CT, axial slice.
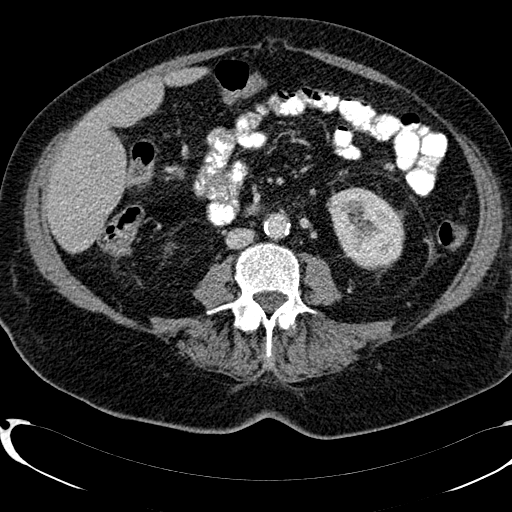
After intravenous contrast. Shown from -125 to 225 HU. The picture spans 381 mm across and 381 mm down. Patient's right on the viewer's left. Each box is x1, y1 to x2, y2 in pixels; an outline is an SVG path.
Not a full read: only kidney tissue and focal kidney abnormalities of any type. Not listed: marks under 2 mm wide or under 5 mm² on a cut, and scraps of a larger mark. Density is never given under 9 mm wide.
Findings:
This cut lies at the very end of the right kidney. Left kidney tissue: outline M351 188L366 189L367 191H370L373 194L379 196L380 198L386 200L394 208L398 217L402 220L404 234L406 235V238L404 239L402 255L400 256L398 261L393 263L390 267H379L378 269H364L363 267L356 265L350 258L347 257L344 253L343 248L340 245L339 239L336 235L335 228L333 227L332 217L331 213L329 212V208L331 206V198L333 195L338 194L339 192L344 191L345 189Z.
Left renal focal abnormality, at x1=325 y1=200 x2=332 y2=209; seen only at its margin on this cut.